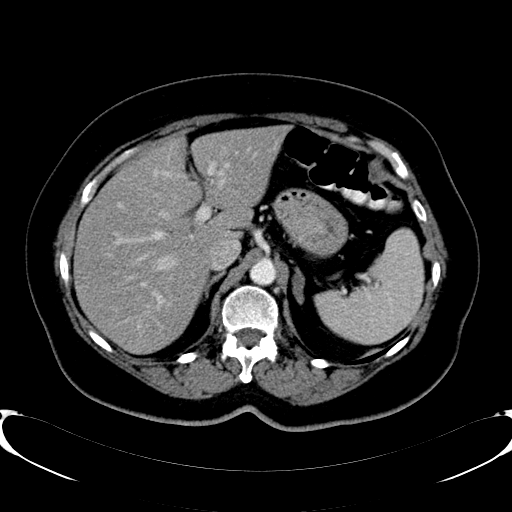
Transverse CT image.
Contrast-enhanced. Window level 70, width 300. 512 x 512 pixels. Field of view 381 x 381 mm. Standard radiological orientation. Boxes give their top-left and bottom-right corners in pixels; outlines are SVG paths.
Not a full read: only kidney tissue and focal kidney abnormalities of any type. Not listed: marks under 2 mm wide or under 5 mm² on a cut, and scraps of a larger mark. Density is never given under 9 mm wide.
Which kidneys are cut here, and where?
The slice lies above the level of the kidneys, by less than 3 cm; no kidney tissue is cut.
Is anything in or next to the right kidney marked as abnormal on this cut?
No.
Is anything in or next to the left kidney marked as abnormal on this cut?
No.